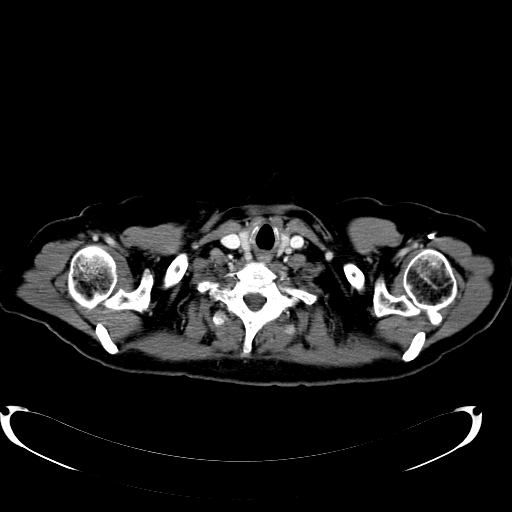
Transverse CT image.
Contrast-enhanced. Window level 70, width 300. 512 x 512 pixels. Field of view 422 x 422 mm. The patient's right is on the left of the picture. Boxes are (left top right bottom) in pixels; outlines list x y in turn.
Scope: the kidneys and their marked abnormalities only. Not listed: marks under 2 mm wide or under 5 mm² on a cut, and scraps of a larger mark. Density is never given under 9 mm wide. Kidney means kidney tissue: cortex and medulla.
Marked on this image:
The slice lies above the level of the kidneys, by about 23 cm; no kidney tissue is cut.